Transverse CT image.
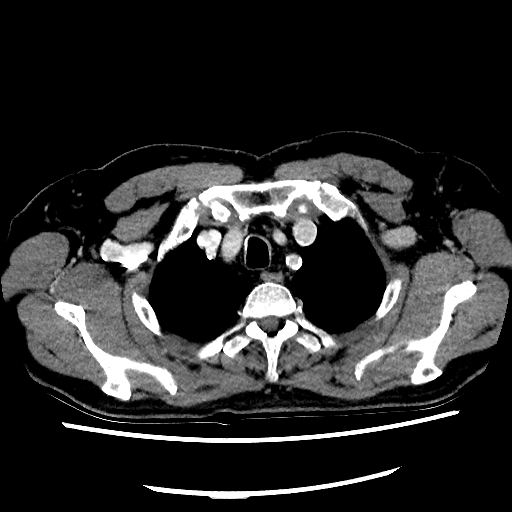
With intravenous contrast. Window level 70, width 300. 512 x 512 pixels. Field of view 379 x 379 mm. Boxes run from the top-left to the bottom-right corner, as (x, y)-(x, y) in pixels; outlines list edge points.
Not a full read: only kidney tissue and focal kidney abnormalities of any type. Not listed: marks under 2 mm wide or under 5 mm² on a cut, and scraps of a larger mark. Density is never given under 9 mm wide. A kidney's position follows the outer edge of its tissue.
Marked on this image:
This slice is about 25 cm above the level of the kidneys and shows no kidney.